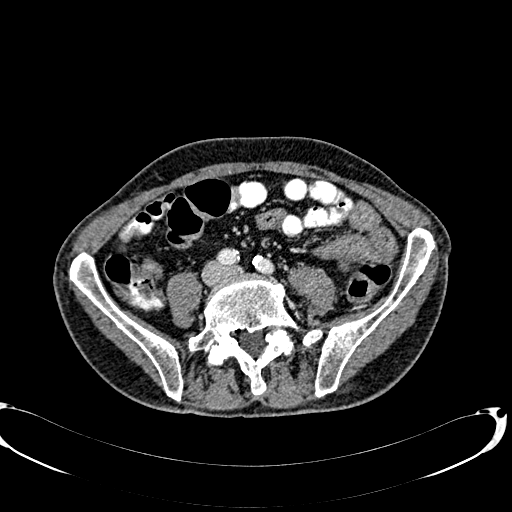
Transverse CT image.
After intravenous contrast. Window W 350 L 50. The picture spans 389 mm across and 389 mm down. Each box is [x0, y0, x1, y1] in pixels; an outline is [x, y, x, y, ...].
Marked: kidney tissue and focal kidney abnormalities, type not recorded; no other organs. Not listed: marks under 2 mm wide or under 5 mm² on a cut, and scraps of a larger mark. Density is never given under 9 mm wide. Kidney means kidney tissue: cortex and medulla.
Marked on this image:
This slice is about 5 cm below the level of the kidney and shows no kidney.